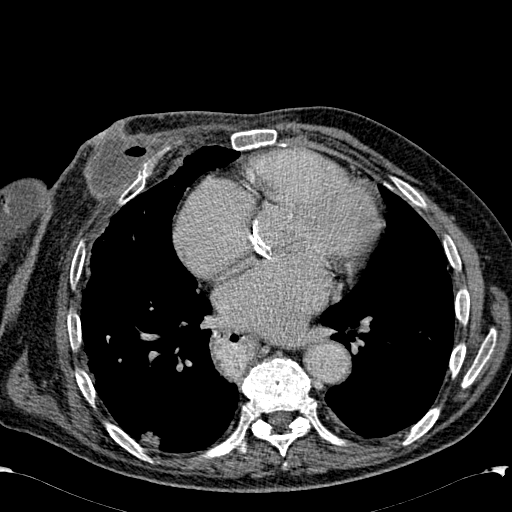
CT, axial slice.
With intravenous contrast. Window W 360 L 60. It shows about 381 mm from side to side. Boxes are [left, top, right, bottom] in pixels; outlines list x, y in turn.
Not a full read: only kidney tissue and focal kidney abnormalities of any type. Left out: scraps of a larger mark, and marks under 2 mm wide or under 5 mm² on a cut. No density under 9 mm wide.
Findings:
No kidney is on this slice, which lies roughly 10 cm above the level of the kidneys.